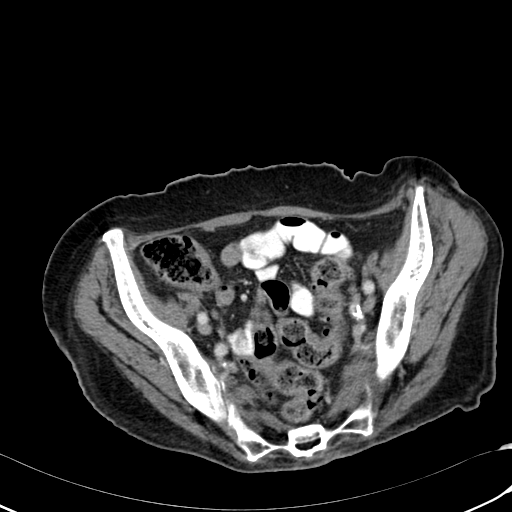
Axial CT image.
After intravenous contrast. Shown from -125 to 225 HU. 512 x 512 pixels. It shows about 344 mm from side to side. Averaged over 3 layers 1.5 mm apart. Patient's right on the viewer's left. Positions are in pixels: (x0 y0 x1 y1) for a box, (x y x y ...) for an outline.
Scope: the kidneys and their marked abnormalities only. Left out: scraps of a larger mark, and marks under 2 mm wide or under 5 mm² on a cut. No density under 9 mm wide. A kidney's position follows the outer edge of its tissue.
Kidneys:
This slice is about 10 cm below the level of the kidneys and shows no kidney.